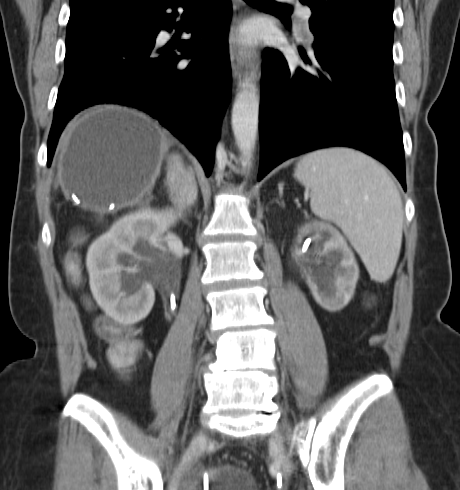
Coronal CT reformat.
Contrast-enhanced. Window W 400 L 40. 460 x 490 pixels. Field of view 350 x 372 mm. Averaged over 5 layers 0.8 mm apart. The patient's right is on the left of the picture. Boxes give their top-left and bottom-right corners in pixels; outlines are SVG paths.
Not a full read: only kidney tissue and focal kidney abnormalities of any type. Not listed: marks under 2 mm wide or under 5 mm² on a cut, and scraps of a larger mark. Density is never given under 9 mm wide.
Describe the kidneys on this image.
Right kidney x1=84 y1=207 x2=178 y2=326. Left kidney tissue: x1=299 y1=220 x2=362 y2=314.
No focal abnormality is marked in either kidney on this image.